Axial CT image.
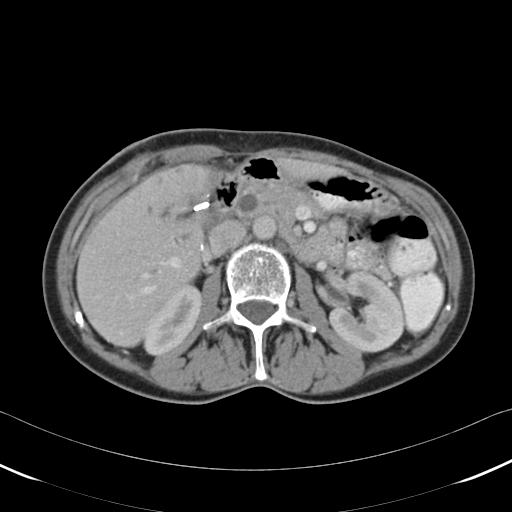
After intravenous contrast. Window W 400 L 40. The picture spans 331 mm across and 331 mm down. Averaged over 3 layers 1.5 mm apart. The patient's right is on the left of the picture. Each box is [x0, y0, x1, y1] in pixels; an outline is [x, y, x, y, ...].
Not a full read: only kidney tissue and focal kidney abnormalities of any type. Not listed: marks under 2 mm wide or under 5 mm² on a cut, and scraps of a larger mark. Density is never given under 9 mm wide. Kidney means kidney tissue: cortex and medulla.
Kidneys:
Right kidney [142, 283, 203, 356]; the slice crosses its upper pole. Left kidney tissue: [327, 271, 405, 353], at the level of its interpolar region.
No lesion is recorded in either kidney on this cut.